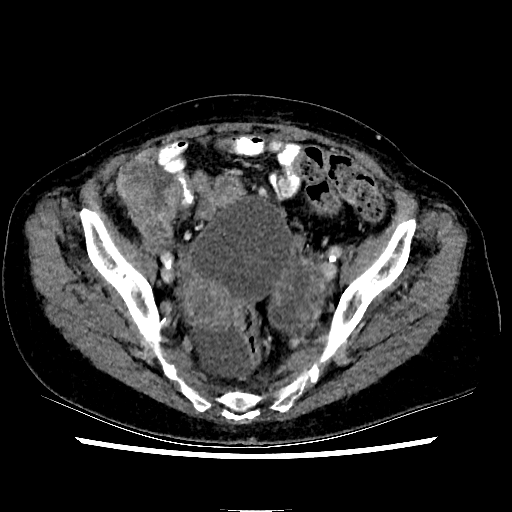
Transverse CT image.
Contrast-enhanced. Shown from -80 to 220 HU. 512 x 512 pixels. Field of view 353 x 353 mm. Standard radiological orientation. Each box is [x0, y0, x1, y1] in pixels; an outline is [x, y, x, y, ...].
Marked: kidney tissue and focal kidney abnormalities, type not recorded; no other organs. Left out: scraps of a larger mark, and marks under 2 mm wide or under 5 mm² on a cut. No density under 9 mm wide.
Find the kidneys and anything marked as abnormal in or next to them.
No kidney is on this slice, which lies about 10 cm below the level of the kidneys.